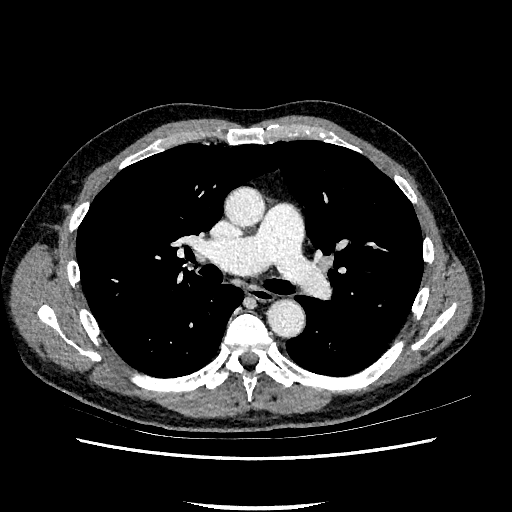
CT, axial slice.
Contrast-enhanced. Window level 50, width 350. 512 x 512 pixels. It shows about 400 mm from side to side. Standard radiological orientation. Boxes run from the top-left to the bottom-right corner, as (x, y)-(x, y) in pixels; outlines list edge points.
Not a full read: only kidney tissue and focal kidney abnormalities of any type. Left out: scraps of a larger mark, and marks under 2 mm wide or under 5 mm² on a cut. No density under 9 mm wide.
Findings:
The slice lies above the level of the kidneys, by roughly 15 cm; no kidney tissue is cut.